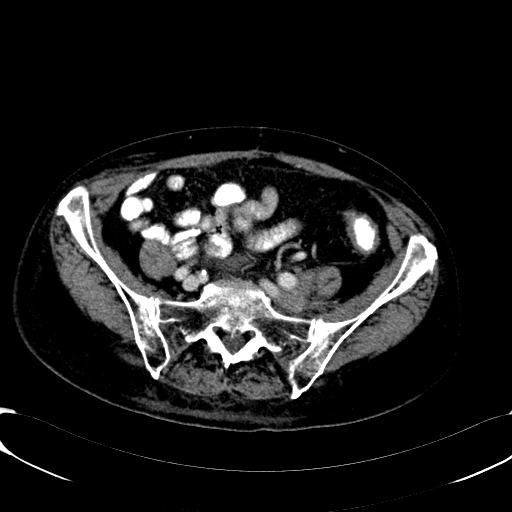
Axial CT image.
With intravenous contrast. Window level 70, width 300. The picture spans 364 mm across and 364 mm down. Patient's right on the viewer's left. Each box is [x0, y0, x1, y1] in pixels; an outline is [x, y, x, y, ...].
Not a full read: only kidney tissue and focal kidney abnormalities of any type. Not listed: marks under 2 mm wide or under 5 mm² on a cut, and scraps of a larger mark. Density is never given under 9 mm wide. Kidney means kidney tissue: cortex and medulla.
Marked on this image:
This slice is about 5 cm below the level of the kidneys and shows no kidney.